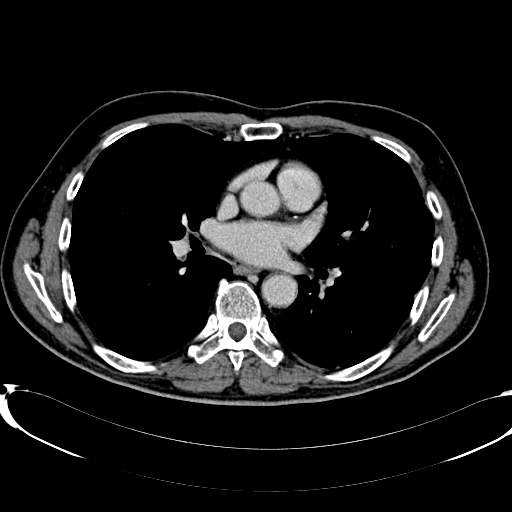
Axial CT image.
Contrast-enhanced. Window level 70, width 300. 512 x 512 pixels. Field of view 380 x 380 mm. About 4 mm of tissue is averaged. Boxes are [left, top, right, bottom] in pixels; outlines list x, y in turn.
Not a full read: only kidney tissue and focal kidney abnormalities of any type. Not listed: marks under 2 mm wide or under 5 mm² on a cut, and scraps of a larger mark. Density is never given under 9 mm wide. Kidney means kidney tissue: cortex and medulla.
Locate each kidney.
No kidney is on this slice, which lies roughly 18 cm above the level of the kidney.
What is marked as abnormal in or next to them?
None.